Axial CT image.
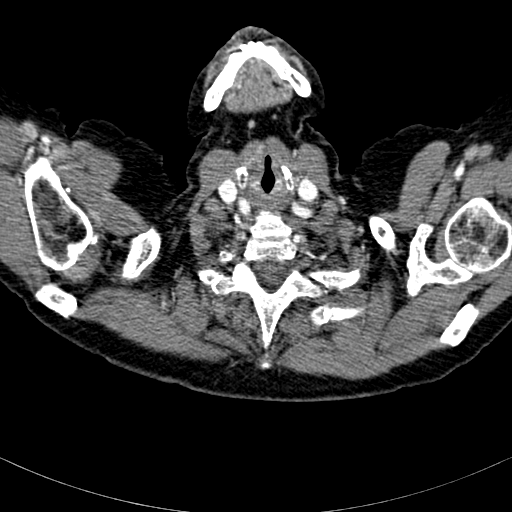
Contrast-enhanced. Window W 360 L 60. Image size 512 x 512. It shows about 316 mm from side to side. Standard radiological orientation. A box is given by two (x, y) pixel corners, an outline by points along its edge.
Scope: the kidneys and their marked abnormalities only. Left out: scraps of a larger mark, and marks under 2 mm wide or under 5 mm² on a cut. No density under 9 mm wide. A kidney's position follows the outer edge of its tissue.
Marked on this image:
The slice lies above the level of the kidneys, by roughly 20 cm; no kidney tissue is cut.